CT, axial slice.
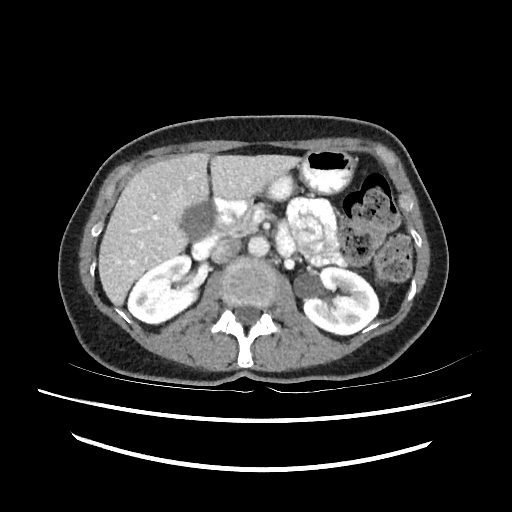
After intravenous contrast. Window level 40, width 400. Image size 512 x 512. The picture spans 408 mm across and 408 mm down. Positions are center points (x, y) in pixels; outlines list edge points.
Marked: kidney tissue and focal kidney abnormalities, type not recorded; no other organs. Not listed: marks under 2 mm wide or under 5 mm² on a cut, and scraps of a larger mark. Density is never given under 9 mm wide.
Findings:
Right kidney tissue: outline (178, 255) (188, 255) (192, 260) (192, 267) (186, 276) (184, 276) (181, 280) (171, 283) (170, 287) (172, 290) (198, 289) (197, 301) (176, 316) (172, 317) (163, 323) (145, 323) (133, 316) (128, 307) (128, 296) (134, 286) (147, 272) (156, 265), at the level of its middle third. Left kidney tissue: outline (333, 267) (358, 273) (365, 278) (375, 291) (375, 295) (379, 302) (379, 310) (374, 319) (359, 331) (351, 335) (339, 335) (330, 333) (312, 323) (304, 312) (304, 302) (308, 298) (318, 299) (327, 304) (331, 309) (337, 309) (336, 295) (340, 295) (343, 293) (339, 289) (330, 290) (325, 285) (322, 278) (322, 271) (324, 270) (324, 268), at the level of its middle third.
No focal abnormality is marked in either kidney on this image.